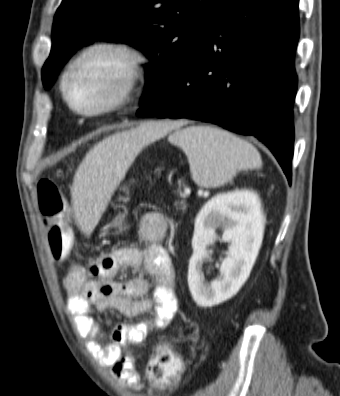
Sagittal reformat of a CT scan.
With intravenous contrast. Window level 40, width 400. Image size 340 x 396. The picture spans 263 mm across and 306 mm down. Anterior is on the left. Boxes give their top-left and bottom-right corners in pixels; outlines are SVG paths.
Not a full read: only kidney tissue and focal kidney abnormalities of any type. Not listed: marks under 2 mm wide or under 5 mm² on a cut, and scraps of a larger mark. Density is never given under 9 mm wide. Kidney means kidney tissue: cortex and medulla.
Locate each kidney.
The left renal parenchyma is at x1=186 y1=187 x2=267 y2=310.
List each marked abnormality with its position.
No focal abnormality is marked in the left kidney on this image.